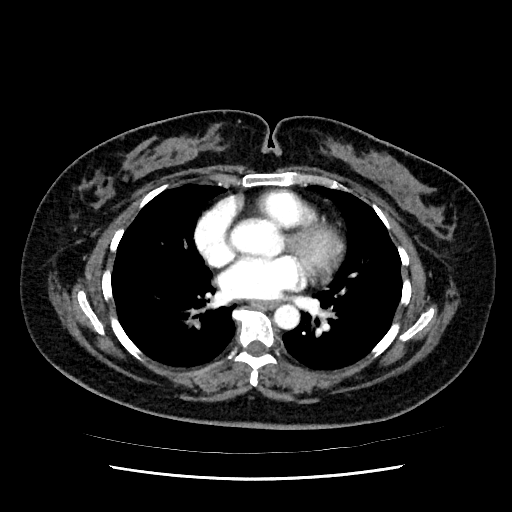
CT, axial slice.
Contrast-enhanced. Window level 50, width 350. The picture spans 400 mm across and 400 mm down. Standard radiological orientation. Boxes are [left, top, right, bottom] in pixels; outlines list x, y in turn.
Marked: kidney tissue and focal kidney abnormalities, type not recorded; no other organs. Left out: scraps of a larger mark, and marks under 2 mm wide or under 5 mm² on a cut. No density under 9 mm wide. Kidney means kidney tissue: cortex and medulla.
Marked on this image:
The slice lies above the level of the kidneys, by roughly 11 cm; no kidney tissue is cut.